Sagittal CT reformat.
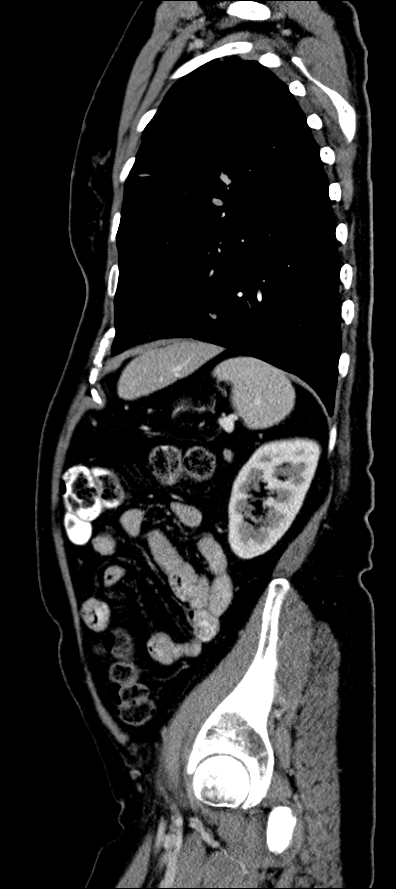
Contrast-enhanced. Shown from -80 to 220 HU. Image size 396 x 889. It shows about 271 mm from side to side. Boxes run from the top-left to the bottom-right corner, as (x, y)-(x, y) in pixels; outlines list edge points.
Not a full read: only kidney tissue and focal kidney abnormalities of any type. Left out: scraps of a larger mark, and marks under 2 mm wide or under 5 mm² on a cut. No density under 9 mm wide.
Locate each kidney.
Left kidney tissue: outline (294, 437) (301, 437) (316, 441) (320, 450) (319, 461) (315, 469) (309, 490) (299, 511) (287, 530) (278, 541) (268, 551) (263, 554) (252, 559) (241, 559) (236, 555) (230, 545) (228, 532) (230, 495) (235, 480) (242, 467) (251, 457) (255, 450) (269, 443) (283, 441).
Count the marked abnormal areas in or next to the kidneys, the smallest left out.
None.
No focal abnormality is marked in the left kidney on this image.